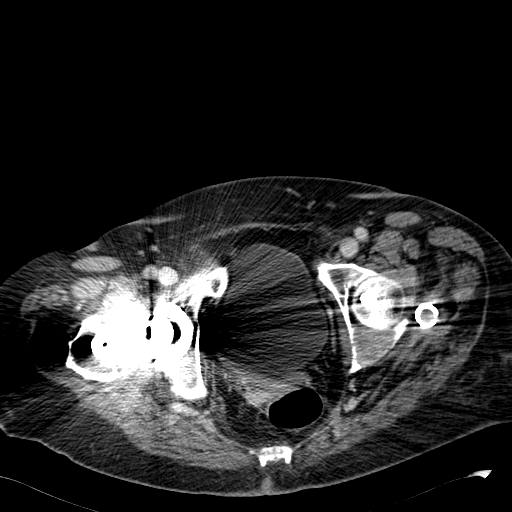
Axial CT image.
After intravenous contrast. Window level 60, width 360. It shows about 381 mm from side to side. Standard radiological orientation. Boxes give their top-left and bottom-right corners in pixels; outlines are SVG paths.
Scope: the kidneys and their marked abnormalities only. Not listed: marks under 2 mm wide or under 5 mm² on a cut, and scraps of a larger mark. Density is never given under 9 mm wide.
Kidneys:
This slice is roughly 14 cm below the level of the kidneys and shows no kidney.